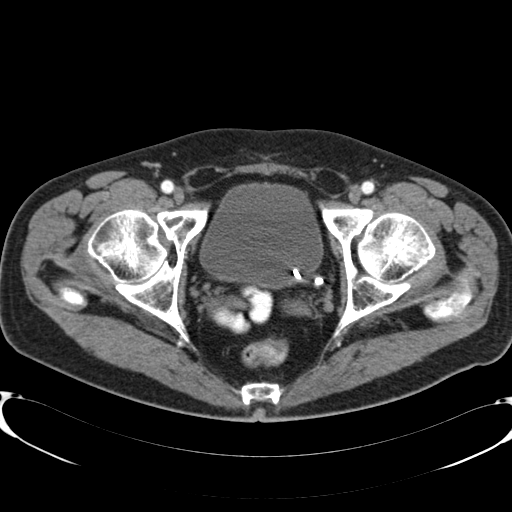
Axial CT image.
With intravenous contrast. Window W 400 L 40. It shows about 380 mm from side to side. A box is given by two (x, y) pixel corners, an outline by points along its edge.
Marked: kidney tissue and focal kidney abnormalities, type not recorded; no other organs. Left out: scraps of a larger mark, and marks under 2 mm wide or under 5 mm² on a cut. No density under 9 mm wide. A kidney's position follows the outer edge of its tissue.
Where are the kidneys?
The slice lies below the level of the kidneys, by roughly 19 cm; no kidney tissue is cut.
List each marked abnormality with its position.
None.